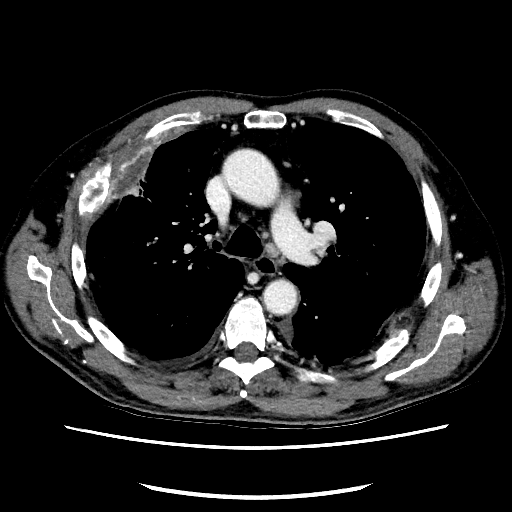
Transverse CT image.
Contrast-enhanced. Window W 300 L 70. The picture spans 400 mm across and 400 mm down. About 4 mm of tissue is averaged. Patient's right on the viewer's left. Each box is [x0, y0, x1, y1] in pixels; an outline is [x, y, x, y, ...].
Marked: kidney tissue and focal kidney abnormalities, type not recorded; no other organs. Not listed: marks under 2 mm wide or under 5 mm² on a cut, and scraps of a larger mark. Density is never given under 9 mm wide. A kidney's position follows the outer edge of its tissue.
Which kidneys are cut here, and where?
This slice is roughly 15 cm above the level of the kidneys and shows no kidney.
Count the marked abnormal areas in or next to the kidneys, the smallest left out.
None.